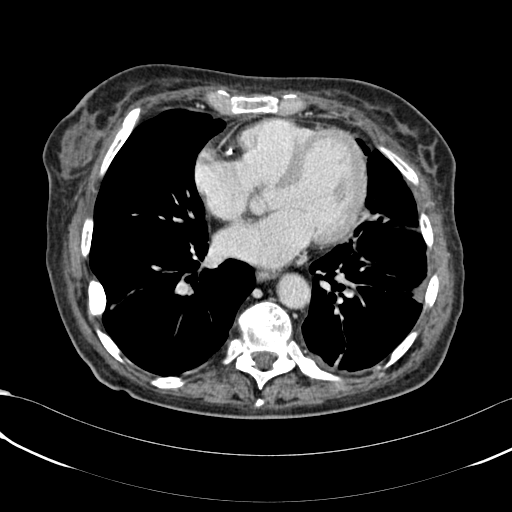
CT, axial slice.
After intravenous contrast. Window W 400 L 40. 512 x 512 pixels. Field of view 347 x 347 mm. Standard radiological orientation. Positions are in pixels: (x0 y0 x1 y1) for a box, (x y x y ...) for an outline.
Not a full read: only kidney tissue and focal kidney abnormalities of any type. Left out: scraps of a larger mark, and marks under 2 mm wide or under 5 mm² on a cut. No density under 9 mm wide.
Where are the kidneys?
No kidney is on this slice, which lies about 7 cm above the level of the kidneys.
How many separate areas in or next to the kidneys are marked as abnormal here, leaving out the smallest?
None.